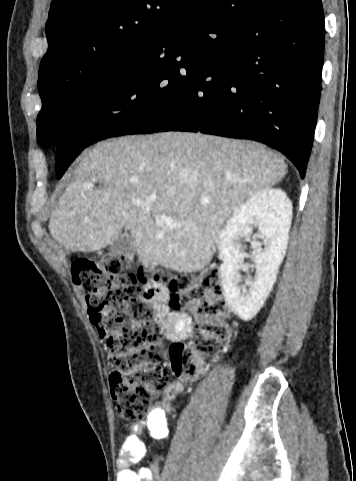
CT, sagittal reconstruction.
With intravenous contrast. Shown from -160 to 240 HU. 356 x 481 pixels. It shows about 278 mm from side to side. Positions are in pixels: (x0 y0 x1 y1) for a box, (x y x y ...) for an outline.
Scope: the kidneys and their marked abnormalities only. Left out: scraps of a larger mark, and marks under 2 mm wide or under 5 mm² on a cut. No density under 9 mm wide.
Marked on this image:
Right kidney tissue: (217 187 295 323).
No focal abnormality is marked in the right kidney on this image.